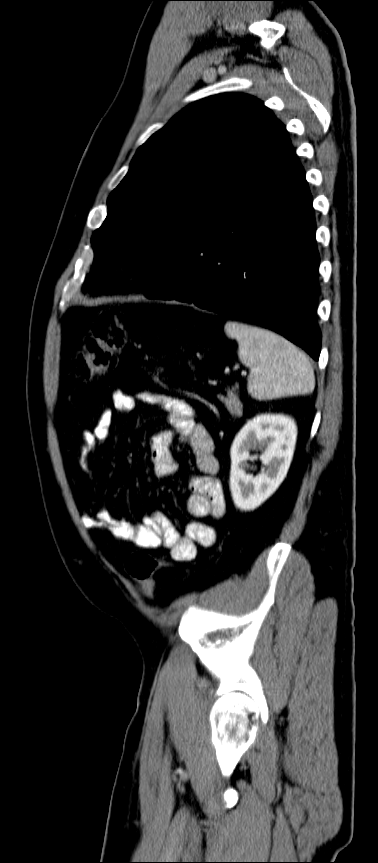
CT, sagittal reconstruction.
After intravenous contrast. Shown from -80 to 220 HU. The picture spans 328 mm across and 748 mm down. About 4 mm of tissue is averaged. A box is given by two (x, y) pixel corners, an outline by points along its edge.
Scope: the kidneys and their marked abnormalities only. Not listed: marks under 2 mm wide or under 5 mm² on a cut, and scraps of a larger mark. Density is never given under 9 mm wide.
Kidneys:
Left kidney (227, 412)-(299, 513).
No abnormality is recorded in the left kidney on this cut.